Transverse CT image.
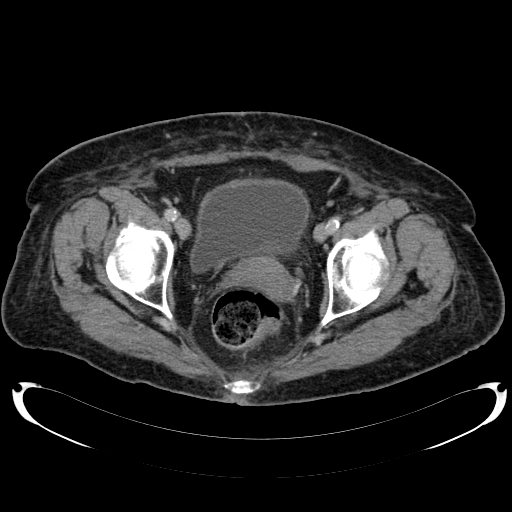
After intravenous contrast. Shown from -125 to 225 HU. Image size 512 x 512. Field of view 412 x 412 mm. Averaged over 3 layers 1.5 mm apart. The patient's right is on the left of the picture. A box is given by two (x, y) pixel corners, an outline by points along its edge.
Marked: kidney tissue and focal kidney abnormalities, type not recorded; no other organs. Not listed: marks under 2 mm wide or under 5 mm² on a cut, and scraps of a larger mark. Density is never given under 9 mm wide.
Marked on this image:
No kidney is on this slice, which lies roughly 14 cm below the level of the kidneys.